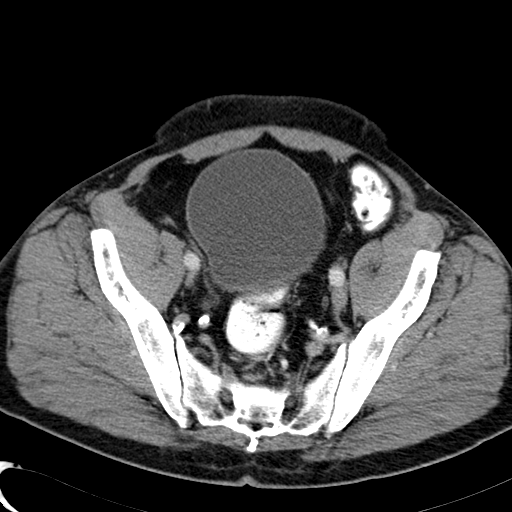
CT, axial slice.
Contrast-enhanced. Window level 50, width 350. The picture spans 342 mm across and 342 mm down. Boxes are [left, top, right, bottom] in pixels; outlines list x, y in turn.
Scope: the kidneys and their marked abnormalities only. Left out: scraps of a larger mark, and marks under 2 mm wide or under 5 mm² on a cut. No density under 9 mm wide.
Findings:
This slice is about 9 cm below the level of the kidneys and shows no kidney.